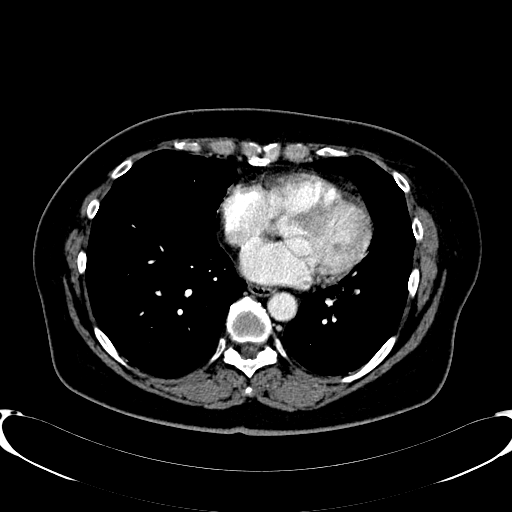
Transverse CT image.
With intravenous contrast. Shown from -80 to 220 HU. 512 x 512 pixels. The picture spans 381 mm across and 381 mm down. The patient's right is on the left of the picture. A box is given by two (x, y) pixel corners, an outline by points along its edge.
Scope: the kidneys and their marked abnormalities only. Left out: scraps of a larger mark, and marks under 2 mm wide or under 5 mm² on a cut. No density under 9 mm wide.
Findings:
This slice is about 10 cm above the level of the kidneys and shows no kidney.